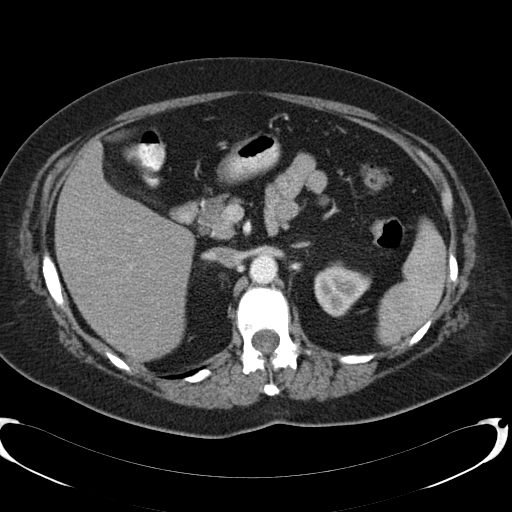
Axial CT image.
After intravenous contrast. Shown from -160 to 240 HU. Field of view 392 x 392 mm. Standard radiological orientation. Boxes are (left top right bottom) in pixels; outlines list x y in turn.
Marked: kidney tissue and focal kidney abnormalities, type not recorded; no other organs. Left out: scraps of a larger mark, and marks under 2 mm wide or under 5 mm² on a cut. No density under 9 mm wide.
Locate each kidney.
The right kidney is not seen on this cut. Left kidney tissue: (313 264 372 319); the slice crosses its upper pole.
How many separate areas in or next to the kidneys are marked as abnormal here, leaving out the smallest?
None.
No focal abnormality is marked in the left kidney on this image.